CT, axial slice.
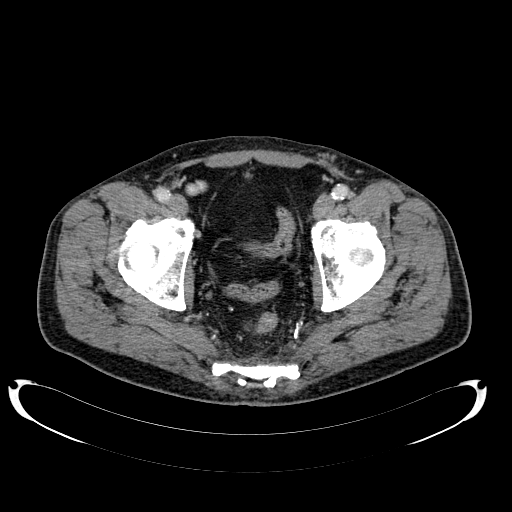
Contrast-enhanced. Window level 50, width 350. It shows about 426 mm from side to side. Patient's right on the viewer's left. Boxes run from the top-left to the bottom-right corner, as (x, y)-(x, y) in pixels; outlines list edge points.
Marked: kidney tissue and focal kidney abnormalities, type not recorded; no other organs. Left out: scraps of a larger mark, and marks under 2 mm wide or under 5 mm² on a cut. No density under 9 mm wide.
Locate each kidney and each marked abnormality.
This slice is roughly 14 cm below the level of the kidneys and shows no kidney.